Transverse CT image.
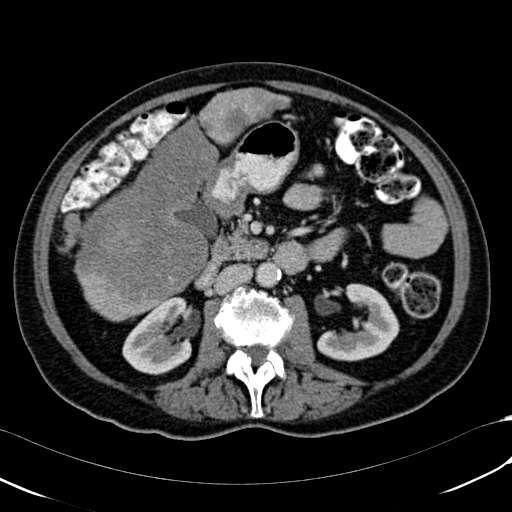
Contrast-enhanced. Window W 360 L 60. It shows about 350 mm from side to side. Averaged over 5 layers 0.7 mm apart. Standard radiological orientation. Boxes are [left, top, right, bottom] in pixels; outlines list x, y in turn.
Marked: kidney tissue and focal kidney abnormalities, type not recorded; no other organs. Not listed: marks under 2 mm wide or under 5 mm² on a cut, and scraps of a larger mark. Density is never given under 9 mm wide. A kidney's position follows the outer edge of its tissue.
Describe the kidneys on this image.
Right kidney tissue: outline [176, 298, 181, 298, 185, 303, 184, 313, 183, 312, 180, 317, 171, 324, 164, 324, 161, 329, 166, 337, 165, 340, 167, 343, 175, 341, 189, 342, 191, 356, 182, 363, 173, 367, 169, 371, 162, 373, 139, 371, 128, 365, 123, 357, 123, 347, 124, 342, 126, 342, 130, 333, 158, 306]; the slice crosses its middle third. Left kidney tissue: outline [353, 284, 363, 284, 372, 287, 383, 295, 398, 322, 398, 333, 389, 344, 386, 350, 369, 358, 341, 359, 325, 355, 318, 350, 318, 342, 325, 333, 331, 332, 334, 334, 337, 334, 344, 332, 357, 332, 361, 330, 366, 324, 366, 320, 368, 317, 368, 309, 363, 304, 357, 305, 352, 302, 350, 298, 346, 295, 346, 288], at the level of its middle third.
No abnormality is recorded in either kidney on this cut.